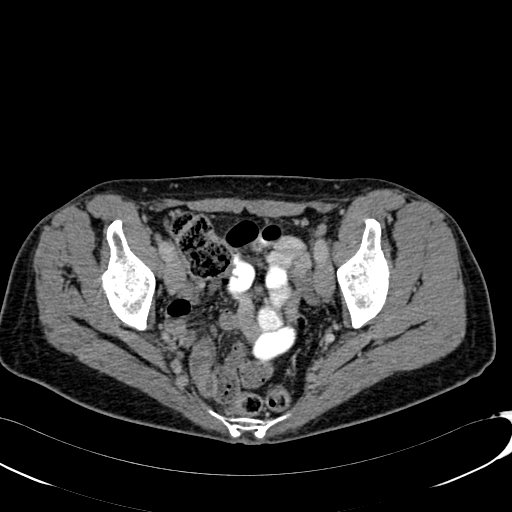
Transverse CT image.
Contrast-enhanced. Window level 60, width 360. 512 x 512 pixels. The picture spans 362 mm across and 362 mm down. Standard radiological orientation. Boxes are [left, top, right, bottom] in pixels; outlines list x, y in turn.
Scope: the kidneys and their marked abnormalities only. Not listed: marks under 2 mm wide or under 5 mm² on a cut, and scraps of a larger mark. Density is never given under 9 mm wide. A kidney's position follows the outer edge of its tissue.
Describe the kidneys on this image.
No kidney is on this slice, which lies about 15 cm below the level of the kidneys.